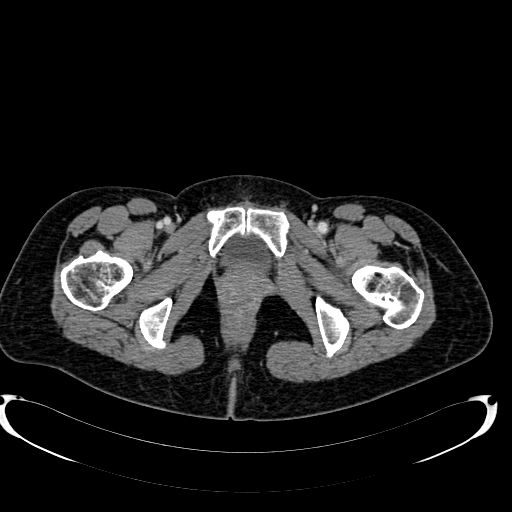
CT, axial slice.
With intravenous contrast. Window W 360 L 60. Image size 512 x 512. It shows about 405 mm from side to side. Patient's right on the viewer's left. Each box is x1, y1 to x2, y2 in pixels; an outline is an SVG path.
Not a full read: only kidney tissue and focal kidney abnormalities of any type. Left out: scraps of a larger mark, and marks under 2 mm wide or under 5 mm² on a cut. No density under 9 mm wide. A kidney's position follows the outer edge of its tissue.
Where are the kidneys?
This slice is roughly 21 cm below the level of the kidney and shows no kidney.
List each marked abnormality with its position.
None.